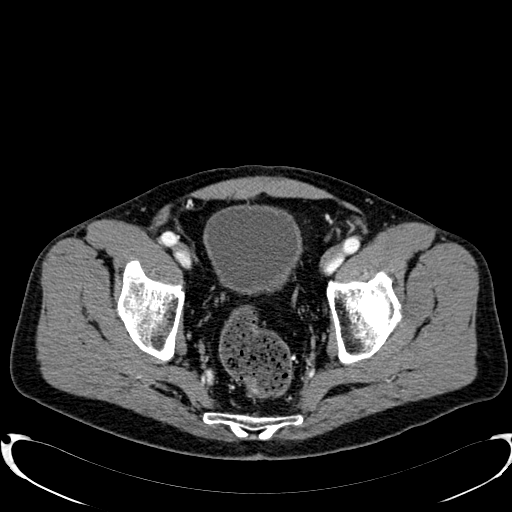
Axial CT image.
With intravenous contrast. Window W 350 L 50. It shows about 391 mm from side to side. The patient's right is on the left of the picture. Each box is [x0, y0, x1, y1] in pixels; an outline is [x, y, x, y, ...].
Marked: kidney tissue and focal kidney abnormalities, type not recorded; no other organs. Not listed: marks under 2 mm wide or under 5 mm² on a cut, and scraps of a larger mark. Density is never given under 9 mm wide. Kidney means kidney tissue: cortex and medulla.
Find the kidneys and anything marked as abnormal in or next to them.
No kidney is on this slice, which lies roughly 13 cm below the level of the kidney.